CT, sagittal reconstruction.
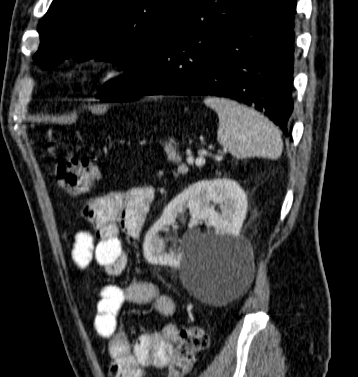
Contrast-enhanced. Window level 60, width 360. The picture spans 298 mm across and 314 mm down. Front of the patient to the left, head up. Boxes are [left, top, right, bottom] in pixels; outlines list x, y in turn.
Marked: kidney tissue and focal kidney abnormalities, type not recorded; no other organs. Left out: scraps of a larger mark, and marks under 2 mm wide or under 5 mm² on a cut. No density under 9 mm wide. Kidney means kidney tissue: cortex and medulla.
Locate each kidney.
Left kidney tissue: outline [213, 178, 230, 178, 234, 180, 237, 182, 241, 190, 246, 195, 247, 211, 245, 220, 240, 230, 241, 236, 233, 236, 230, 234, 216, 234, 214, 231, 215, 229, 213, 227, 207, 228, 208, 225, 206, 222, 202, 220, 195, 220, 191, 216, 189, 211, 185, 211, 183, 213, 179, 213, 178, 218, 166, 229, 163, 230, 161, 240, 168, 251, 176, 250, 181, 253, 179, 268, 170, 267, 168, 265, 156, 265, 154, 263, 149, 263, 144, 256, 144, 240, 149, 229, 163, 214, 169, 202, 192, 184, 200, 182, 202, 180, 210, 180].
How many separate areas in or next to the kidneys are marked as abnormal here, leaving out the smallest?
One.
- The left kidney has an abnormality of 72 by 68 mm, outline [193, 227, 198, 227, 203, 233, 206, 232, 209, 227, 215, 227, 214, 230, 217, 234, 232, 234, 234, 236, 243, 236, 245, 238, 250, 238, 251, 244, 254, 249, 253, 250, 255, 274, 251, 287, 240, 299, 232, 301, 222, 306, 204, 305, 189, 294, 183, 287, 178, 274, 179, 263, 181, 259, 181, 254, 178, 247, 181, 244, 181, 238, 185, 235, 184, 233, 188, 229, 191, 229]; mean about 5 HU, near water density, lower than the kidney tissue beside it (about 115 HU).